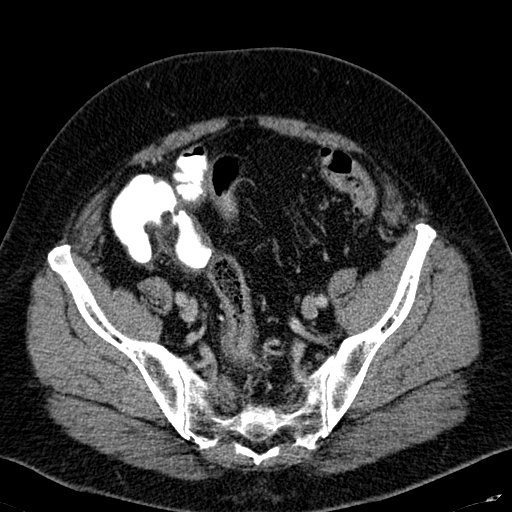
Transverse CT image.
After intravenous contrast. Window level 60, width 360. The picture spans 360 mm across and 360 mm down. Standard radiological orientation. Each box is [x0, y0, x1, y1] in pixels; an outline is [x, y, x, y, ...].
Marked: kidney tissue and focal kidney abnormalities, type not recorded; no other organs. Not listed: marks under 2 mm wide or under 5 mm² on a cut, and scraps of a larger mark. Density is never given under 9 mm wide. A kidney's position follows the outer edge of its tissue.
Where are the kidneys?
No kidney is on this slice, which lies about 11 cm below the level of the kidneys.
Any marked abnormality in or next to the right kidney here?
No.
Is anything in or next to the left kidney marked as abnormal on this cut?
No.